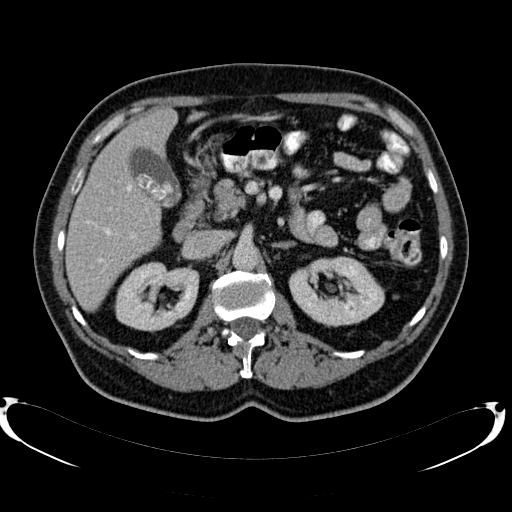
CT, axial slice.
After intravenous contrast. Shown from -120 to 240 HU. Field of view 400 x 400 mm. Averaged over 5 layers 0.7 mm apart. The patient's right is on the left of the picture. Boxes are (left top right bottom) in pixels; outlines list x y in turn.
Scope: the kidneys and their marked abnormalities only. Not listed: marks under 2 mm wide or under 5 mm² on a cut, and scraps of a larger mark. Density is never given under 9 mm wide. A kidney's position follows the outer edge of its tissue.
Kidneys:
Right kidney tissue: outline (151 263 158 263 163 265 164 269 167 270 168 274 168 272 178 268 188 268 194 270 198 275 198 289 196 300 185 316 161 330 144 331 120 323 117 319 115 307 118 292 124 281 137 268). Left kidney tissue: outline (335 257 346 257 360 262 369 271 372 278 375 280 375 283 383 290 384 303 382 306 372 317 361 323 354 325 337 326 319 323 318 321 312 319 294 301 291 288 289 287 289 280 291 279 292 275 313 261 318 261 322 259 333 259), at the level of its mid portion.
No lesion is recorded in either kidney on this cut.